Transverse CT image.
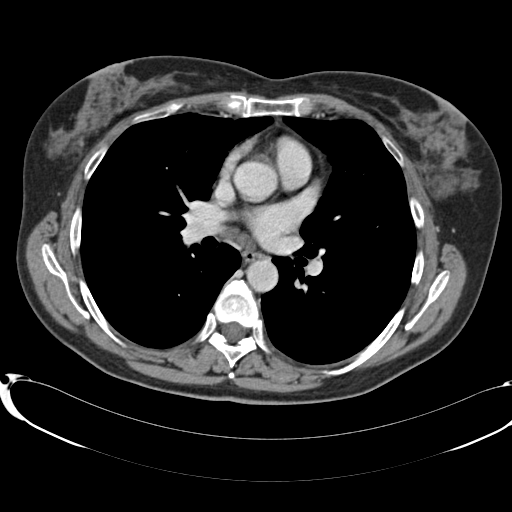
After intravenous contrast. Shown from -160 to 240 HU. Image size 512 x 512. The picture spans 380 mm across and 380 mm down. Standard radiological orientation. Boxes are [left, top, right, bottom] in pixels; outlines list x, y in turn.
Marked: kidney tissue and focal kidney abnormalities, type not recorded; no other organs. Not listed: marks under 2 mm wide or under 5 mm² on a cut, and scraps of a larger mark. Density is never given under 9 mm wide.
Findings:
No kidney is on this slice, which lies about 16 cm above the level of the kidneys.